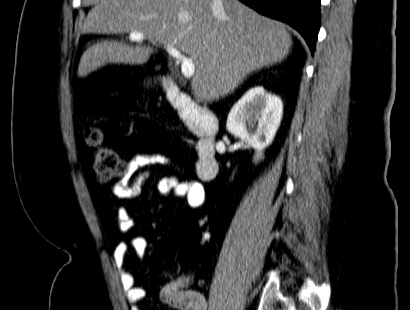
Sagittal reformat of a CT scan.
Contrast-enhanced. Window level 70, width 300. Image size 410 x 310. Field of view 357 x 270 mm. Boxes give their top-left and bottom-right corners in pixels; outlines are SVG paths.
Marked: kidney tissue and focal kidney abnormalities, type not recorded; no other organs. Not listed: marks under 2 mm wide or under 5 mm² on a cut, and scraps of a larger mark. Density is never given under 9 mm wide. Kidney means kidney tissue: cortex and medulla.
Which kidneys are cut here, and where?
Right kidney tissue: outline M255 86H262L269 93L280 98L282 102V115L278 129L271 143L261 152L255 150L242 138L234 136L227 129L229 112L231 111L236 102L251 88Z.
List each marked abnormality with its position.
0.9 x 0.8 cm abnormality of the right kidney, at x1=256 y1=132 x2=267 y2=144.